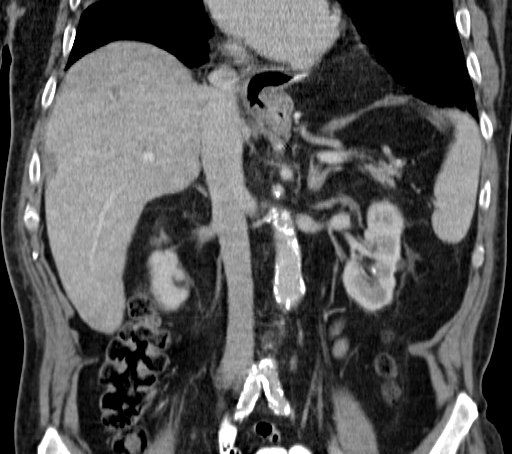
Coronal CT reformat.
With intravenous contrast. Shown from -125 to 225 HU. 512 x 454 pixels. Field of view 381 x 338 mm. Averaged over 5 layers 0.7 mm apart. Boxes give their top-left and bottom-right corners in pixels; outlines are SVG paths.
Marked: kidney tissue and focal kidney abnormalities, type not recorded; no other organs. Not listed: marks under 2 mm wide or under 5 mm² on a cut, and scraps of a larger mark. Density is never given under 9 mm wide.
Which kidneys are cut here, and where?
Right kidney tissue: outline M164 249L172 250L178 257L180 267L184 271L185 278L177 281L176 283L180 286H186L188 290V296L183 304L174 310H163L158 303L156 295L152 289V268L150 266V256L153 253L159 252Z. Left kidney tissue: outline M377 201H388L395 204L403 218L401 223L400 239L401 256L396 263L397 272L394 275L395 287L390 304L378 310L369 311L360 306L347 294L343 285V270L347 261L354 260L361 264L365 276L370 281H374L376 279L375 251L365 246L363 242L368 228L367 215L370 205Z.
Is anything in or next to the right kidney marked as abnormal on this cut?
None to list on this cut.
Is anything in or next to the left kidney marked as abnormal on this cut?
Yes. 10 x 8 mm abnormality of the left kidney, lateral part, at x1=394 y1=257 x2=407 y2=272.